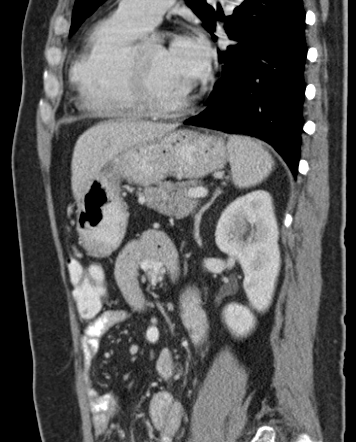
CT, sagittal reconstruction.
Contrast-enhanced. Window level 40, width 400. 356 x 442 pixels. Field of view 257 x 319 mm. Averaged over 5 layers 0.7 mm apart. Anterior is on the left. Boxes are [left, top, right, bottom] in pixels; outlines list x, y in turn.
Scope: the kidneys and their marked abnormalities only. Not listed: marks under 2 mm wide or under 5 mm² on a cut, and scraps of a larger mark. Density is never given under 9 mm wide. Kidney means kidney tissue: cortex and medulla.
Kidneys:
Left kidney tissue: outline [257, 190, 267, 191, 273, 198, 272, 203, 274, 207, 276, 222, 279, 229, 279, 277, 276, 282, 273, 298, 269, 307, 263, 312, 258, 313, 254, 309, 252, 311, 256, 322, 256, 326, 253, 331, 244, 338, 236, 338, 233, 336, 233, 333, 224, 322, 222, 310, 226, 305, 233, 302, 237, 302, 244, 306, 248, 306, 250, 303, 243, 286, 244, 273, 239, 262, 235, 257, 222, 252, 217, 246, 215, 241, 216, 225, 222, 212, 235, 199].